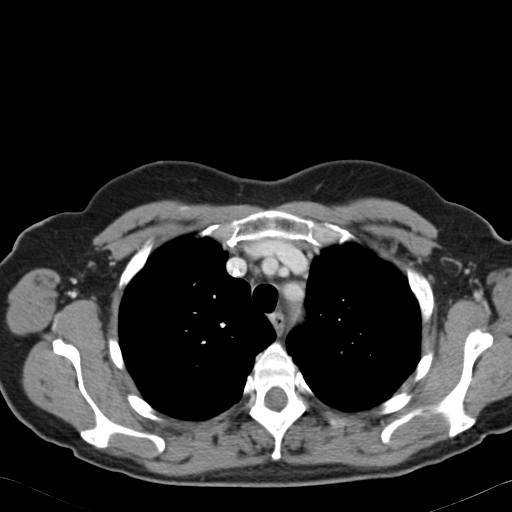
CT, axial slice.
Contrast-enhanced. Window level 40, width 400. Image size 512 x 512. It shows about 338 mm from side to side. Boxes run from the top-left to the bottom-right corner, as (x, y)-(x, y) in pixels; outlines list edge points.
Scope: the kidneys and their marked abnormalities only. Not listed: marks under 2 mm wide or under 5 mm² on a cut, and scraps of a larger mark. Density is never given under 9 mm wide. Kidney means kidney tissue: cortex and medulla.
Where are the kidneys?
The slice lies above the level of the kidneys, by roughly 18 cm; no kidney tissue is cut.
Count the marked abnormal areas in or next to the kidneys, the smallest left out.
None.